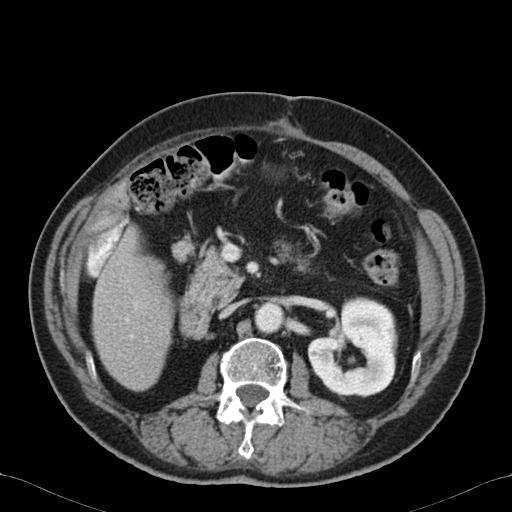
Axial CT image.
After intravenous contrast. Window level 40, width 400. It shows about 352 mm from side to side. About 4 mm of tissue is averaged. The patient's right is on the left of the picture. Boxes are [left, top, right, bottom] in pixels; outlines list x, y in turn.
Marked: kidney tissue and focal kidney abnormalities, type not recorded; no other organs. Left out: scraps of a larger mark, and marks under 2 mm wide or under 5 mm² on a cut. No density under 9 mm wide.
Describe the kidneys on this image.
The right renal fossa holds no kidney. Left kidney tissue: outline [356, 298, 370, 299, 382, 304, 387, 308, 394, 319, 395, 330, 395, 372, 392, 381, 389, 382, 382, 389, 383, 391, 379, 391, 370, 396, 364, 397, 356, 395, 337, 394, 331, 391, 324, 382, 315, 374, 308, 356, 308, 347, 313, 340, 319, 338, 336, 337, 342, 343, 343, 349, 340, 352, 334, 354, 334, 359, 336, 364, 345, 373, 362, 368, 367, 364, 366, 355, 360, 349, 357, 349, 347, 339, 341, 330, 342, 309, 349, 300].
Lesion of the left kidney, at [311, 350, 318, 356]; smaller than 5 mm in this plane.